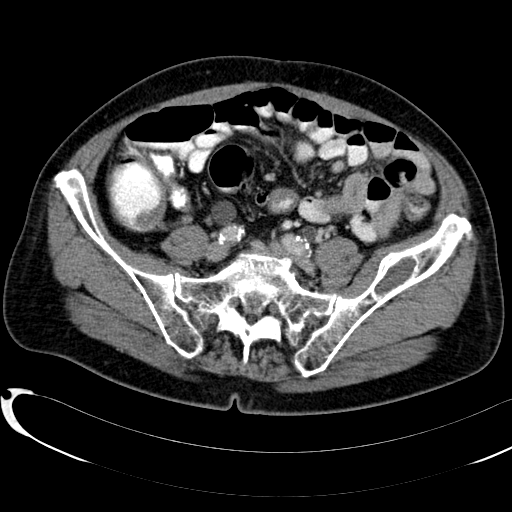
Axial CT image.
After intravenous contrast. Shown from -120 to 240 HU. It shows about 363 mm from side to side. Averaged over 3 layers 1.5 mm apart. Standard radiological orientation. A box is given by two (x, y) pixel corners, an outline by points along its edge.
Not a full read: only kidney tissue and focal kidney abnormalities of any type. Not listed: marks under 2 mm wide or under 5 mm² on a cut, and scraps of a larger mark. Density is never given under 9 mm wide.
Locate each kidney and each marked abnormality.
This slice is about 3 cm below the level of the kidneys and shows no kidney.